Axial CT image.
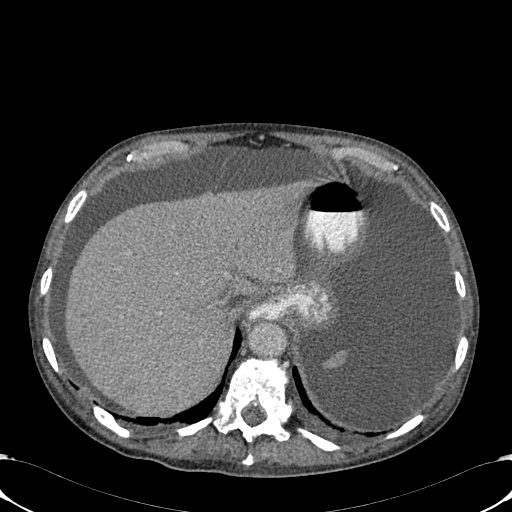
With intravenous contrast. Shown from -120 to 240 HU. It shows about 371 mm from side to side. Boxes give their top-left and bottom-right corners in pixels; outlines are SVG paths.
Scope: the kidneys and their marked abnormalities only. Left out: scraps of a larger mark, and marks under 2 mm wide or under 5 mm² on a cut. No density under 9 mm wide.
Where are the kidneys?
The slice lies above the level of the kidneys, by about 6 cm; no kidney tissue is cut.
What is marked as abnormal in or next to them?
None.